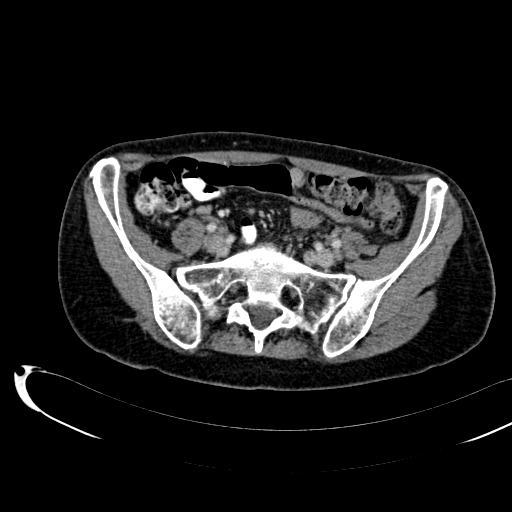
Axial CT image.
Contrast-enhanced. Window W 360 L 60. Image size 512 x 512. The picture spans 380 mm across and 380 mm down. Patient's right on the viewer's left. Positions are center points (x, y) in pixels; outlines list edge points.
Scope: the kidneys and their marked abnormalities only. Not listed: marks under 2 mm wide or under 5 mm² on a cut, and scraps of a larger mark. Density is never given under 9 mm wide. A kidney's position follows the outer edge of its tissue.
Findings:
No kidney is on this slice, which lies roughly 9 cm below the level of the kidneys.